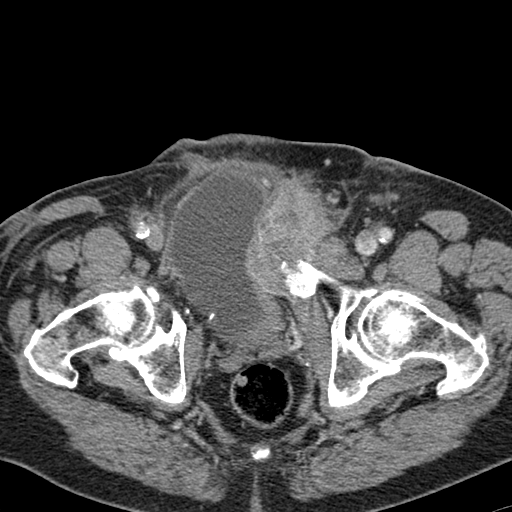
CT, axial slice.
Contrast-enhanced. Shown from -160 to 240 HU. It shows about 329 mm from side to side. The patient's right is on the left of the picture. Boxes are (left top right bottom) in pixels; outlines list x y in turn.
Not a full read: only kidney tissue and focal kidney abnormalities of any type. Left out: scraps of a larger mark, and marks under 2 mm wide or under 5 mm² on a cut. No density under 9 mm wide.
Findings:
This slice is about 17 cm below the level of the kidneys and shows no kidney.